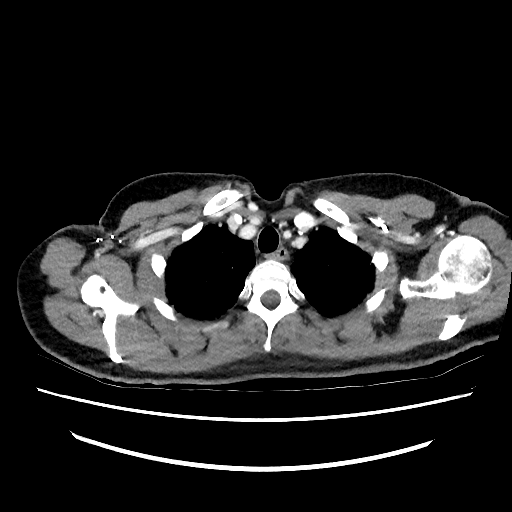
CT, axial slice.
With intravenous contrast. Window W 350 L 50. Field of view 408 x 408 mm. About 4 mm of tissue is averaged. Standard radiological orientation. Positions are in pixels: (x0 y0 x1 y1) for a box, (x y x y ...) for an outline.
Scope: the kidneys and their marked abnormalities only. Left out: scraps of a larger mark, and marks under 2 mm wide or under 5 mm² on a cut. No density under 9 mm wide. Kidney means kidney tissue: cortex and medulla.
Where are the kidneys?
This slice is about 24 cm above the level of the kidneys and shows no kidney.
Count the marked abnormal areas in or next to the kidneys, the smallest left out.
None.